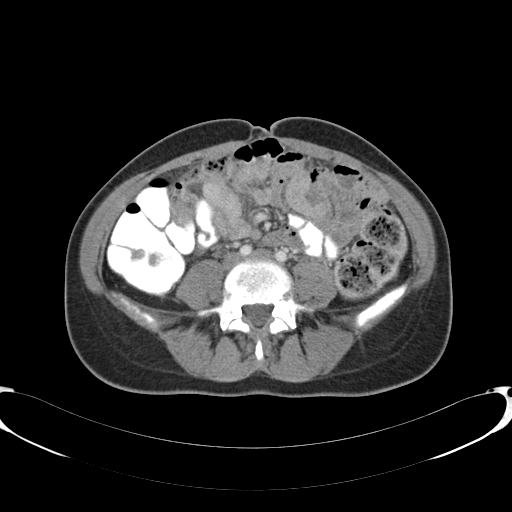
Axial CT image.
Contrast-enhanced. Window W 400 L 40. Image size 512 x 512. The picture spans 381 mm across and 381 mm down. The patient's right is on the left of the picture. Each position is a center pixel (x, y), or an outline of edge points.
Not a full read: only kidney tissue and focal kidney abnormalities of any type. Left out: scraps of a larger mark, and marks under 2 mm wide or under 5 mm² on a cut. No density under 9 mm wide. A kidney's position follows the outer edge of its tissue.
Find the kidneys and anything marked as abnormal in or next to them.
The slice lies below the level of the kidneys, by less than 3 cm; no kidney tissue is cut.